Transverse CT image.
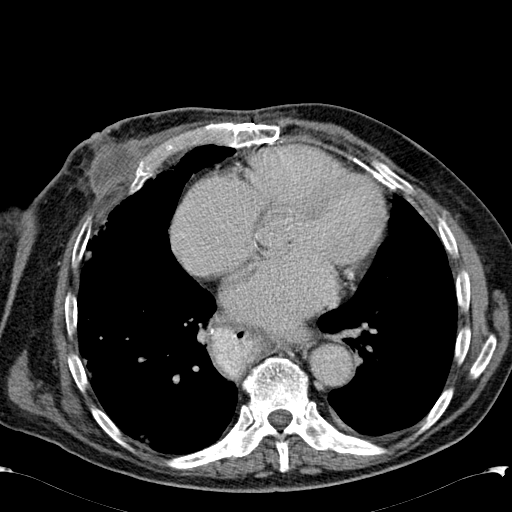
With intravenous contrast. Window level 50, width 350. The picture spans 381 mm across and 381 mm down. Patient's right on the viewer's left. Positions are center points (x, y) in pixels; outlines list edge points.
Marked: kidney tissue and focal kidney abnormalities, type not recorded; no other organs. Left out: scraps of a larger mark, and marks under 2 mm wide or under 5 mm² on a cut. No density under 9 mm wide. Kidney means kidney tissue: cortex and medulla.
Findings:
The slice lies above the level of the kidneys, by roughly 9 cm; no kidney tissue is cut.